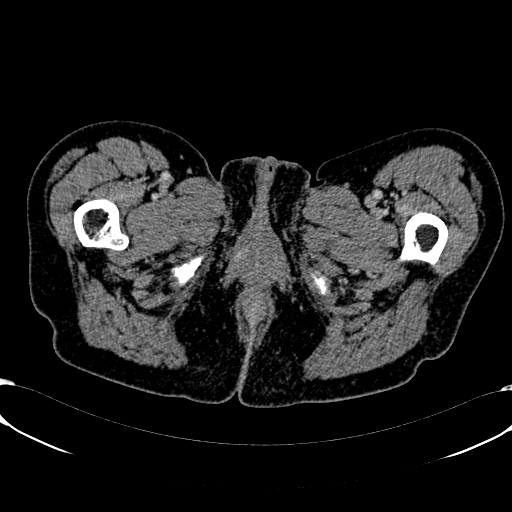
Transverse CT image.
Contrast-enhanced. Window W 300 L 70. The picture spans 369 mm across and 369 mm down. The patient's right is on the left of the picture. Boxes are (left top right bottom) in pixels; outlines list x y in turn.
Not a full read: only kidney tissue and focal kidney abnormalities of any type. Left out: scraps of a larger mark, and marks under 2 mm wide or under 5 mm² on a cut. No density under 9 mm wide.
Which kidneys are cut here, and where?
No kidney is on this slice, which lies about 23 cm below the level of the kidneys.
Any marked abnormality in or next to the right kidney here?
No.
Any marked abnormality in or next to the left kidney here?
No.